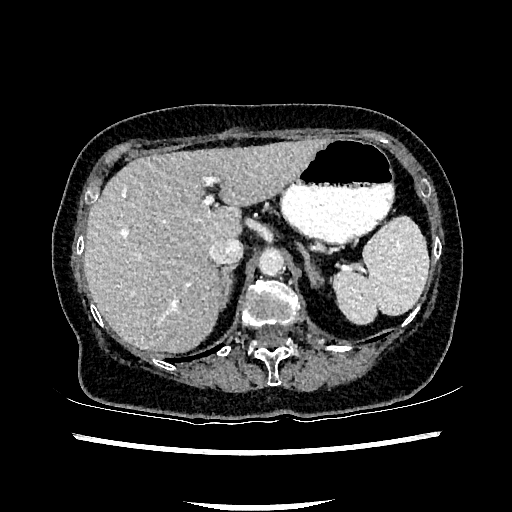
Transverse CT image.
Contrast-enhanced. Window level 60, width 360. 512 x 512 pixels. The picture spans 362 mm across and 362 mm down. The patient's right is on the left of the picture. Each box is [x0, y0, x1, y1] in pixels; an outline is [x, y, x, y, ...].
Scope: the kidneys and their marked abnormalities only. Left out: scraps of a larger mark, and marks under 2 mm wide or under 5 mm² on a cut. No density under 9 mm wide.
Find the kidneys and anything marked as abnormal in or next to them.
No kidney is on this slice, which lies less than 3 cm above the level of the kidneys.